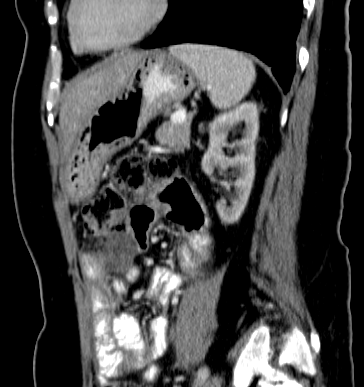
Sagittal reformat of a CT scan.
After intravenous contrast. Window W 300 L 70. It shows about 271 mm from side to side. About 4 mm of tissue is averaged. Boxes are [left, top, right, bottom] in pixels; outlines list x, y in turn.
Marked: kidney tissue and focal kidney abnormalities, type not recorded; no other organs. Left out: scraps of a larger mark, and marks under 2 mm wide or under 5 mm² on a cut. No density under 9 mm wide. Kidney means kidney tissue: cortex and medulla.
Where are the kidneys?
Left kidney tissue: outline [245, 102, 253, 102, 259, 108, 259, 130, 255, 149, 255, 177, 247, 205, 239, 221, 233, 224, 225, 224, 221, 221, 218, 216, 217, 203, 222, 198, 225, 199, 225, 203, 227, 205, 230, 205, 232, 203, 231, 198, 234, 192, 233, 182, 235, 180, 235, 177, 230, 170, 227, 170, 224, 173, 221, 173, 219, 170, 216, 170, 212, 176, 207, 176, 202, 171, 201, 163, 202, 158, 209, 146, 208, 128, 210, 123, 218, 114, 232, 109].
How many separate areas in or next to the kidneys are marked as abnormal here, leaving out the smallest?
None.
No focal abnormality is recorded in the left kidney on this cut.